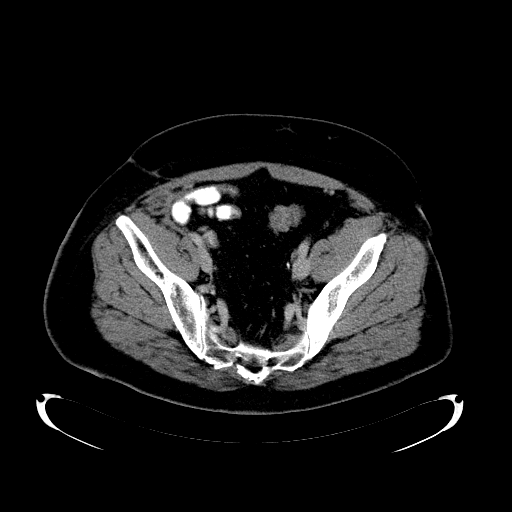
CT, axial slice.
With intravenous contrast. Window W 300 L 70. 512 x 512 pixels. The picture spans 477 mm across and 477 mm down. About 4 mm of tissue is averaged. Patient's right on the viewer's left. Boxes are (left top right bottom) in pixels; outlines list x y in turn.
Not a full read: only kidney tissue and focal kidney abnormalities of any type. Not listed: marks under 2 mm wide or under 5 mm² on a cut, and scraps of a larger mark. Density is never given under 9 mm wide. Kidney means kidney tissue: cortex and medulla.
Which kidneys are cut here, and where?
The slice lies below the level of the kidneys, by about 14 cm; no kidney tissue is cut.
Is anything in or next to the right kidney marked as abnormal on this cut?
No.
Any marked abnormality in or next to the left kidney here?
No.